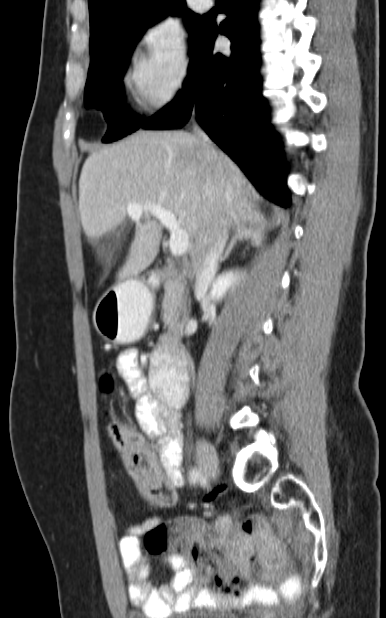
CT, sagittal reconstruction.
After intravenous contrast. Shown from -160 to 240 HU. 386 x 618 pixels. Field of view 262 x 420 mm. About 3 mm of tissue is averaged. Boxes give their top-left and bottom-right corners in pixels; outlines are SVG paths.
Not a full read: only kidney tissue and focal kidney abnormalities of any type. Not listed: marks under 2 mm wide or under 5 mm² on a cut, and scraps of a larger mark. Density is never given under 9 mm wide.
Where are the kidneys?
Right kidney tissue: outline M233 270H241V277L239 281L231 286L226 293V296L223 299L214 300L211 296L212 283L222 274L227 272H231Z.
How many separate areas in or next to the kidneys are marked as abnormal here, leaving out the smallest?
None.
The right kidney shows no marked abnormality here.